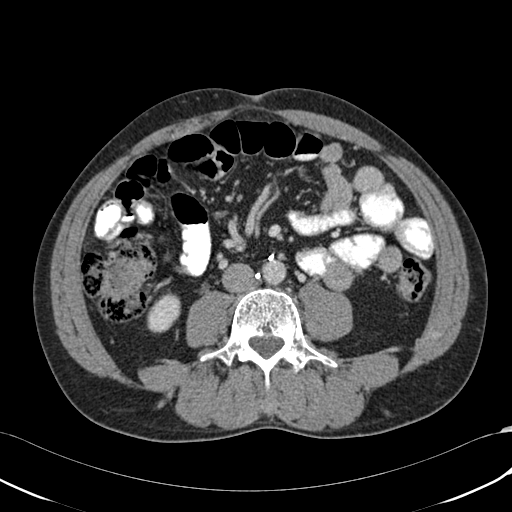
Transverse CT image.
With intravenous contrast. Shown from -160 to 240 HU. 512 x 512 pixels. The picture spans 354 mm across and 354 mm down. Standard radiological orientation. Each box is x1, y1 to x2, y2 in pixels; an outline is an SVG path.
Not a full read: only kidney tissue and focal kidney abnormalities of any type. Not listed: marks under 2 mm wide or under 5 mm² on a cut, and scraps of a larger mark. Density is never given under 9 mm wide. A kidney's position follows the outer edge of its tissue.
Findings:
The right renal parenchyma is at x1=147 y1=292 x2=182 y2=333, at the level of its lower pole. This cut lies at the very end of the left kidney.
No focal lesion is recorded in the right kidney on this cut.